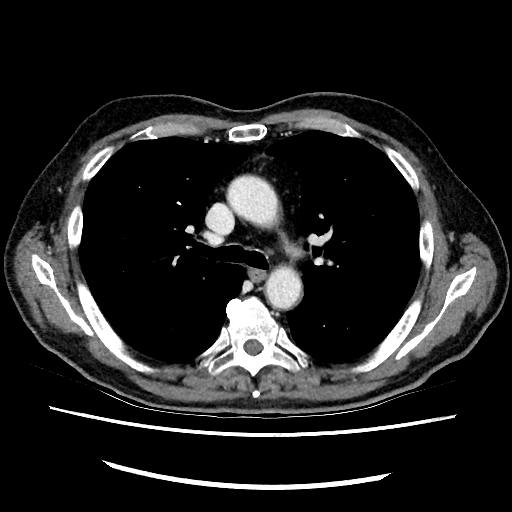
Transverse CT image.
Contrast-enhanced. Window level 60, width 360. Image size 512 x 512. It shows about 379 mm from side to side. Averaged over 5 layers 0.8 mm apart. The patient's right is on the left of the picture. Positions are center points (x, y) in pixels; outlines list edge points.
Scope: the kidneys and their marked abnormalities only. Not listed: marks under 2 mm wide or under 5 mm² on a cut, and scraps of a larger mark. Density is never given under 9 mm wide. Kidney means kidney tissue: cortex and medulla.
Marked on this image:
This slice is about 18 cm above the level of the kidneys and shows no kidney.